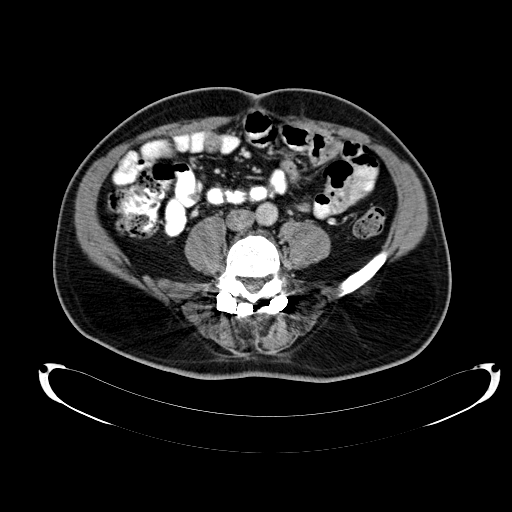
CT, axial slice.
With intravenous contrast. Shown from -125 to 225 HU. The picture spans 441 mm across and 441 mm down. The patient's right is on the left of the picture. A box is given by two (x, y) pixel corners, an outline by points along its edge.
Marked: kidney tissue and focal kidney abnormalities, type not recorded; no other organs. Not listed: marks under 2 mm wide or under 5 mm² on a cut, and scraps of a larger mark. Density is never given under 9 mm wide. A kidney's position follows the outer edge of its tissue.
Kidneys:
The slice lies below the level of the kidneys, by less than 3 cm; no kidney tissue is cut.